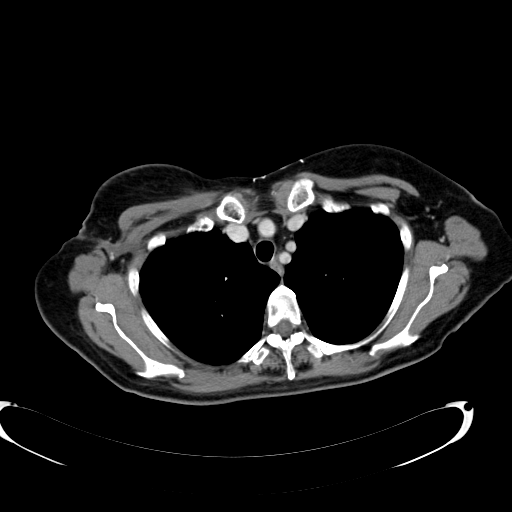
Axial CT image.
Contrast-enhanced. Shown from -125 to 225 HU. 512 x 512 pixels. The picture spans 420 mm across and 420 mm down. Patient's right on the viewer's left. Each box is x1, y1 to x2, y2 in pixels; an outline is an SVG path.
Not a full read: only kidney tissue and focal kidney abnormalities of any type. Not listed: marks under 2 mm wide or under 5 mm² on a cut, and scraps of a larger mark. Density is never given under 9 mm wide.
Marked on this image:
The slice lies above the level of the kidneys, by roughly 21 cm; no kidney tissue is cut.